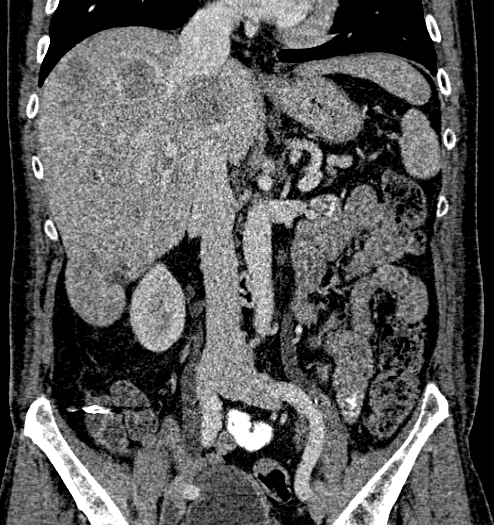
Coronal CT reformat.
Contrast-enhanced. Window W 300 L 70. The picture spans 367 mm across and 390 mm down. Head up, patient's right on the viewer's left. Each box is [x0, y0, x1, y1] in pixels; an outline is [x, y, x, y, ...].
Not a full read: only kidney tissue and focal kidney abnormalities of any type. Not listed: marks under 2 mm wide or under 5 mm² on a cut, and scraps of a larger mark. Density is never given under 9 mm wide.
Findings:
Right kidney tissue: [129, 266, 188, 355]. The left kidney is not seen on this cut.
No lesion is recorded in the right kidney on this cut.